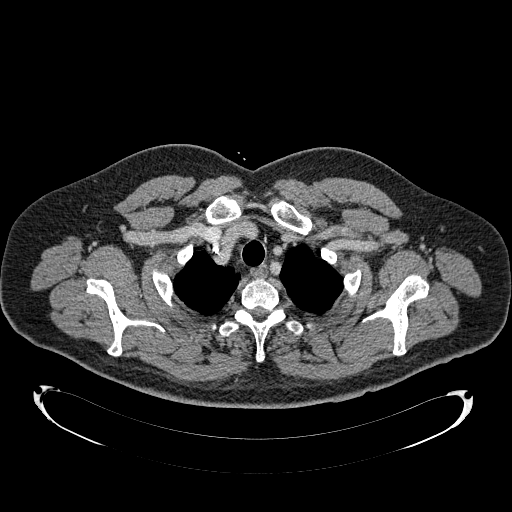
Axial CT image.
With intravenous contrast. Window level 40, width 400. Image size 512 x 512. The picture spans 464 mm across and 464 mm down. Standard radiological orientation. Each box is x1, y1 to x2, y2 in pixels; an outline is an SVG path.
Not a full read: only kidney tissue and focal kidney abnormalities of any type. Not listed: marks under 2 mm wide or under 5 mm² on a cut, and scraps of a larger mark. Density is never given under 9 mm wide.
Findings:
This slice is roughly 26 cm above the level of the kidneys and shows no kidney.